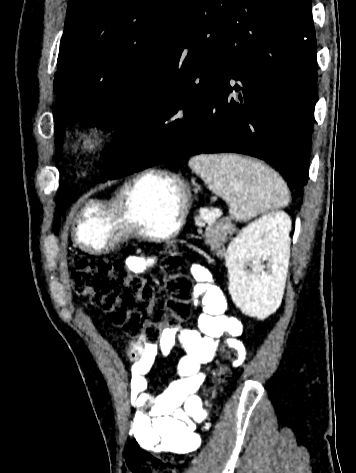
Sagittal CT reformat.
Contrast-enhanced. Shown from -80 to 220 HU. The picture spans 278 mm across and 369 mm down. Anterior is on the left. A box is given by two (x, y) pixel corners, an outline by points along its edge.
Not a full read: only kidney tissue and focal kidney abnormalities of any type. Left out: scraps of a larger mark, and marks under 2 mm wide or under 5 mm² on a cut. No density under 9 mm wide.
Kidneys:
Left kidney (224, 209)-(293, 321).
The left kidney shows no marked focal abnormality here.